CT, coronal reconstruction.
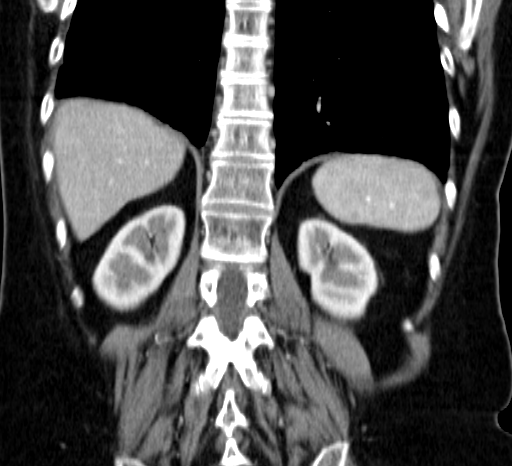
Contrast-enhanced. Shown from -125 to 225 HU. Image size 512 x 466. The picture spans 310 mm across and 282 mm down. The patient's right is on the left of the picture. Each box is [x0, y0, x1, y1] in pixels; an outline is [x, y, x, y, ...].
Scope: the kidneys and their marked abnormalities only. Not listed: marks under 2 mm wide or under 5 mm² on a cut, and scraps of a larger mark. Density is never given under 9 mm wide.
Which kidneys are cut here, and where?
Right kidney tissue: outline [164, 203, 171, 203, 181, 208, 185, 218, 184, 232, 173, 269, 157, 290, 152, 292, 131, 307, 122, 307, 115, 305, 100, 297, 93, 283, 95, 272, 105, 252, 119, 231, 129, 221, 146, 211, 149, 211, 156, 206, 160, 206]. Left kidney tissue: outline [309, 216, 318, 216, 332, 223, 369, 251, 374, 266, 374, 271, 376, 273, 377, 282, 374, 292, 368, 299, 363, 309, 357, 315, 335, 314, 323, 306, 312, 295, 311, 276, 301, 269, 299, 262, 300, 235, 302, 223].
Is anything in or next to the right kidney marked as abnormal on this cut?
No. No focal abnormality is marked in the right kidney on this image.
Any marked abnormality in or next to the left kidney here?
None to list on this cut.